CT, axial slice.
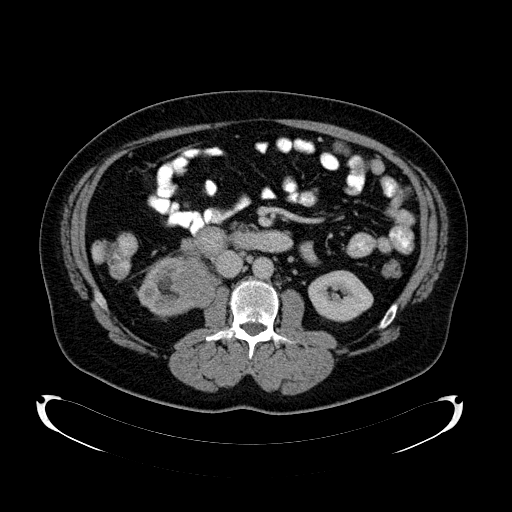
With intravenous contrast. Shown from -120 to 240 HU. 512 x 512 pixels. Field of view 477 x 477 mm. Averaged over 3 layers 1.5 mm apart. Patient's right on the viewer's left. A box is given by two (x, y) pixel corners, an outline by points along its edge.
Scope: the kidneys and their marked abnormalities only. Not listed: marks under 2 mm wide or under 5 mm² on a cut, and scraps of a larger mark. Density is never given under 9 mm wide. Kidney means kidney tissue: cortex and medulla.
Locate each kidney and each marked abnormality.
Right kidney tissue: in two parts, outline (179, 257) (188, 257) (188, 260) (182, 266) (178, 266) (176, 268) (180, 269) (180, 283) (177, 286) (179, 291) (187, 301) (194, 304) (195, 307) (173, 315) (159, 315) (148, 307) (142, 305) (139, 296) (140, 288) (143, 285) (146, 276) (153, 266) (164, 259) and (206, 285)-(218, 307). The left renal parenchyma is at (307, 269)-(376, 324).
The right kidney has a focal abnormality of 47 x 38 mm, medial part, outline (189, 259) (199, 259) (203, 263) (205, 268) (211, 271) (210, 273) (214, 276) (213, 278) (219, 281) (214, 285) (213, 289) (210, 292) (212, 295) (209, 299) (207, 305) (208, 307) (198, 307) (187, 302) (179, 292) (177, 284) (180, 282) (180, 270) (176, 268) (180, 268) (180, 267) (177, 266) (181, 266) (185, 261); average density 65 HU, similar to the adjacent parenchyma (65 HU).
No focal abnormality is marked in the left kidney on this image.